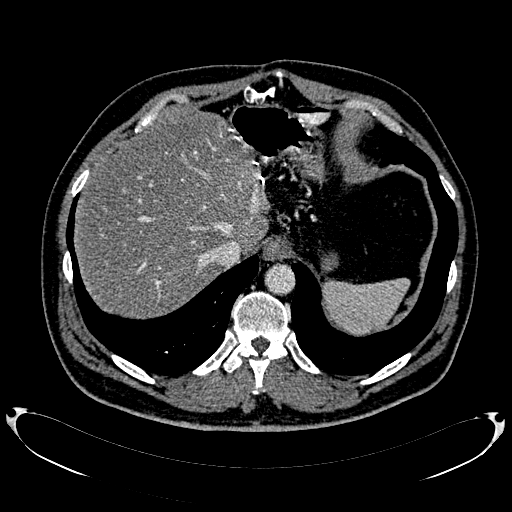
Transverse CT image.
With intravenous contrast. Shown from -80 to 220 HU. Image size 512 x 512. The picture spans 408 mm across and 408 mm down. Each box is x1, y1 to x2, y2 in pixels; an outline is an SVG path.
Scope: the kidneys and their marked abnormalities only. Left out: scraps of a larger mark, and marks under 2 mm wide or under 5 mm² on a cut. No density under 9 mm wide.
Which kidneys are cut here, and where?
The slice lies above the level of the kidneys, by roughly 7 cm; no kidney tissue is cut.
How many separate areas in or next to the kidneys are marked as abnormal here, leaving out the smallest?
None.